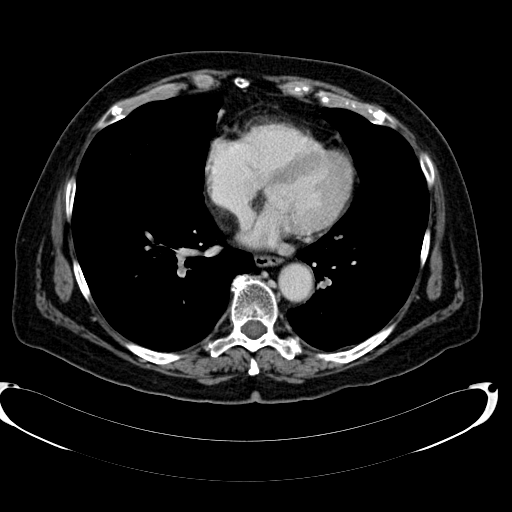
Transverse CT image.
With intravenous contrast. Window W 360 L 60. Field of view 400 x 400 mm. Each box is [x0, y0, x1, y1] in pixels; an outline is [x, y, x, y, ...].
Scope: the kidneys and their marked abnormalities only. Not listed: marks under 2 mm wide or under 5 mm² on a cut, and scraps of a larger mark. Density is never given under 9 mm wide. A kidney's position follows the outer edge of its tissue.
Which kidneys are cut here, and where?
This slice is about 10 cm above the level of the kidneys and shows no kidney.
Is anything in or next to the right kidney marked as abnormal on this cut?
No.
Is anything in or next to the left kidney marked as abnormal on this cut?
No.